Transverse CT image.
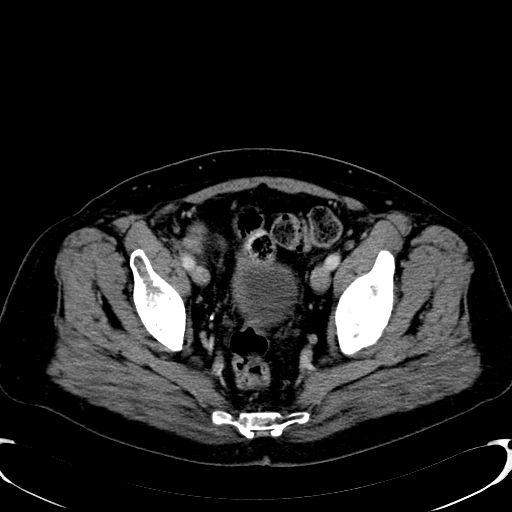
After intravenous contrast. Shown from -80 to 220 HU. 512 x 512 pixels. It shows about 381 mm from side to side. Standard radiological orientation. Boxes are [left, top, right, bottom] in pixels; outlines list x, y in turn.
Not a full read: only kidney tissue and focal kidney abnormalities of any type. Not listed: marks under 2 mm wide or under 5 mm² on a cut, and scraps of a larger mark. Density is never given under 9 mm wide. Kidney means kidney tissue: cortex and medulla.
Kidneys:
No kidney is on this slice, which lies roughly 14 cm below the level of the kidneys.